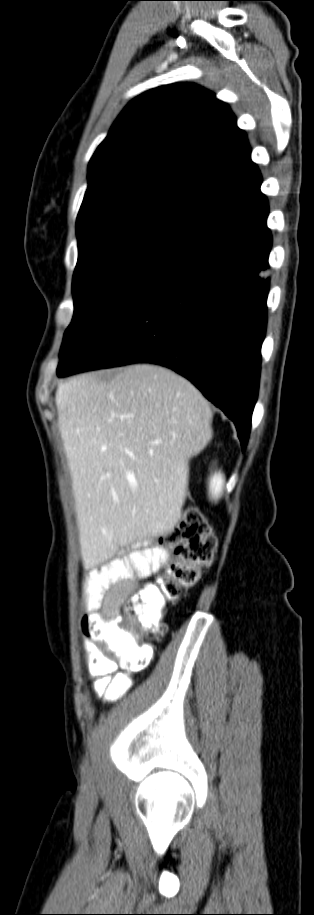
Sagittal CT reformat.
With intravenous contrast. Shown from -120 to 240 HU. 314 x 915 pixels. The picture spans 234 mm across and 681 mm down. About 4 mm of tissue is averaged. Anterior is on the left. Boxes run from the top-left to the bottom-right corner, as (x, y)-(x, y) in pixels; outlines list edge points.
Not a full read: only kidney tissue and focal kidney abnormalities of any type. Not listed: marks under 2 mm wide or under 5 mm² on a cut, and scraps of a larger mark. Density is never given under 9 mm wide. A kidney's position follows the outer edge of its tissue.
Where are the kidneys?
Right kidney (207, 469)-(227, 501).
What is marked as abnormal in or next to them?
The right kidney shows no marked abnormality here.